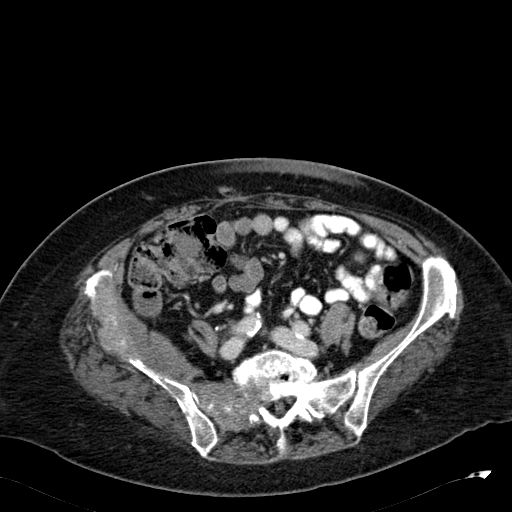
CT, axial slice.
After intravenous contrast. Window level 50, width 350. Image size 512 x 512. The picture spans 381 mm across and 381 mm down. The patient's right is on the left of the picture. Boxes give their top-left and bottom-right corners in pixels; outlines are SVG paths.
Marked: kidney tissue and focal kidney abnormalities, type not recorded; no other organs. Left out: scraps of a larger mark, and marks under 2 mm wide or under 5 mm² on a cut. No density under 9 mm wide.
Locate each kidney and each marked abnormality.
The slice lies below the level of the kidneys, by about 4 cm; no kidney tissue is cut.